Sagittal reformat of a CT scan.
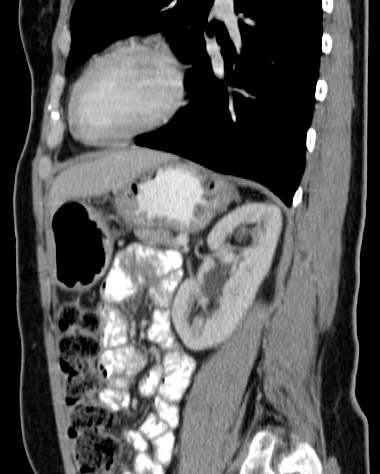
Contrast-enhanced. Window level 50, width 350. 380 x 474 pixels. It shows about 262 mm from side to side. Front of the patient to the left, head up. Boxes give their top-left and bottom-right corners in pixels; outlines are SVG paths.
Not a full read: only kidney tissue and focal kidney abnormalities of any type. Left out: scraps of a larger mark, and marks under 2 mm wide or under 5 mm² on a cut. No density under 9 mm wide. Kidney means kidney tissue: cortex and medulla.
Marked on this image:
Left kidney tissue: outline M252 203H264L268 206L276 205L279 207L280 211L279 213L282 220L281 230L268 272L259 284L257 288L258 291L255 294L254 300L251 302L242 318L235 325V330L224 341L203 350H194L191 348H187L176 330L171 315L175 296L182 286V284L187 279H193L195 290L197 292L199 290L198 294L196 293L194 295L196 296H203L208 298L203 305L195 301H194L191 304L187 316V321L190 326H193L196 319L199 316L206 319L210 317L218 309V301L224 292L226 281L235 275L236 270L233 265L229 263H224L221 260L219 253L209 247L208 236L212 229L226 215L244 205Z.
Left renal abnormality, at x1=264 y1=199 x2=273 y2=207; smaller than 5 mm in this plane.